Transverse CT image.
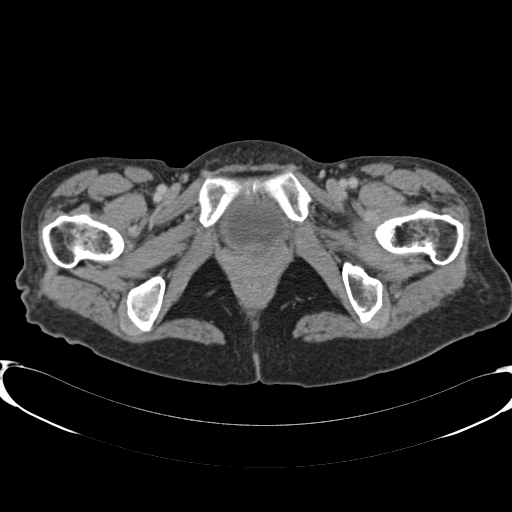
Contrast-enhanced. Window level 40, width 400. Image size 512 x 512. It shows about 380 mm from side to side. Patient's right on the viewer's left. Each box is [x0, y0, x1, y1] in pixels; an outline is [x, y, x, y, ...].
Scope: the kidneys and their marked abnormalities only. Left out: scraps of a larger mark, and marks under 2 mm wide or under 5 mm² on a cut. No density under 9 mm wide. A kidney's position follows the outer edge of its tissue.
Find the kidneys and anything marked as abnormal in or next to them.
No kidney is on this slice, which lies about 18 cm below the level of the kidneys.